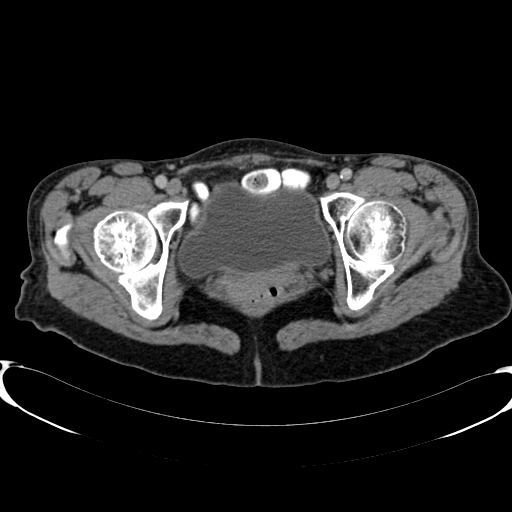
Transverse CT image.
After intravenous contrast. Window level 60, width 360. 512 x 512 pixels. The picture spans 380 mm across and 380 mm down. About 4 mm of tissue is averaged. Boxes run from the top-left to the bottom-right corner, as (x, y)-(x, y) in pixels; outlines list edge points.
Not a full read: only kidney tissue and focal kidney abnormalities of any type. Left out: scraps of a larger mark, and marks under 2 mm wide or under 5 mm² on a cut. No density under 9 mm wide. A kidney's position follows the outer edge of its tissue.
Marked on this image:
The slice lies below the level of the kidneys, by roughly 15 cm; no kidney tissue is cut.